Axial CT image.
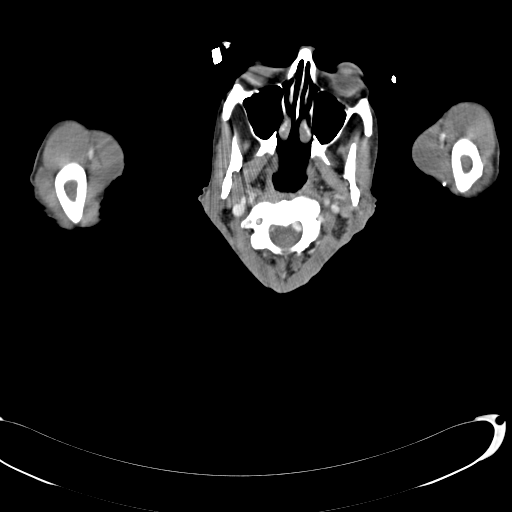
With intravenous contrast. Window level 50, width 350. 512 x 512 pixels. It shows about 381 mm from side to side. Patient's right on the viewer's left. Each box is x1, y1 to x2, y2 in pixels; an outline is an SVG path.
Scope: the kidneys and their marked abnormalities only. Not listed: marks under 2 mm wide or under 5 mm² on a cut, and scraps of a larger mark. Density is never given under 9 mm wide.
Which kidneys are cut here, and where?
This slice is roughly 42 cm above the level of the kidney and shows no kidney.
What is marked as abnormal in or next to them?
None.